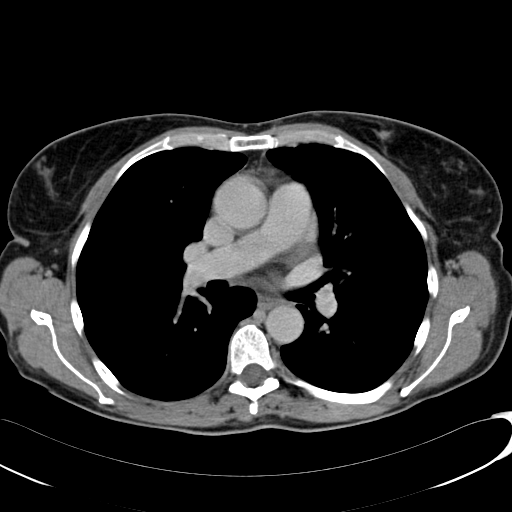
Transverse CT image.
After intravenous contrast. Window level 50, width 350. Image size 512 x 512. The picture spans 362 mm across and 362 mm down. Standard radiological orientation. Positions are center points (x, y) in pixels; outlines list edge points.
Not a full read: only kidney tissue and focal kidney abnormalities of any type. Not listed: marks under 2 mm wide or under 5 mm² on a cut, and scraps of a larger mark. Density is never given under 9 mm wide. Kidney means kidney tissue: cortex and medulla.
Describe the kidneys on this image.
This slice is about 11 cm above the level of the kidneys and shows no kidney.